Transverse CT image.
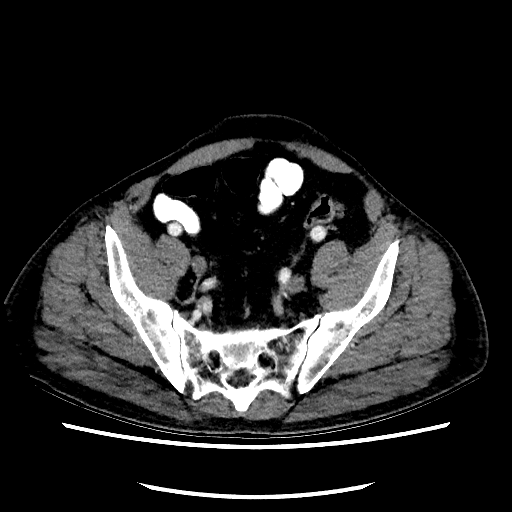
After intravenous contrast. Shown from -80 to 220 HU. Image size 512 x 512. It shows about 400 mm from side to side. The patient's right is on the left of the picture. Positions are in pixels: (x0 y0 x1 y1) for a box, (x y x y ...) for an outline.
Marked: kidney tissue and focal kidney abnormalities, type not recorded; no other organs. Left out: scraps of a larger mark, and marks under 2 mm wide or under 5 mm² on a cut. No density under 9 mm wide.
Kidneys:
The slice lies below the level of the kidneys, by roughly 11 cm; no kidney tissue is cut.